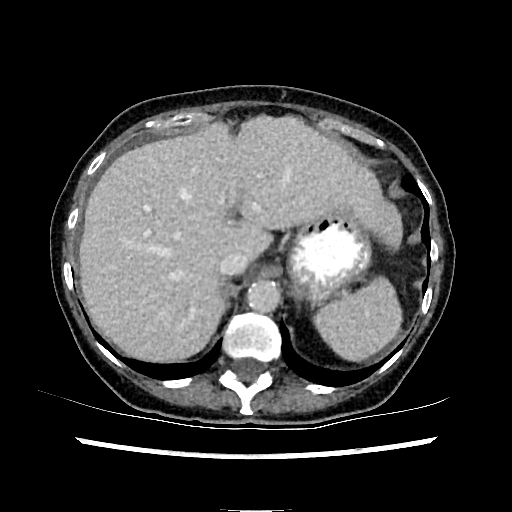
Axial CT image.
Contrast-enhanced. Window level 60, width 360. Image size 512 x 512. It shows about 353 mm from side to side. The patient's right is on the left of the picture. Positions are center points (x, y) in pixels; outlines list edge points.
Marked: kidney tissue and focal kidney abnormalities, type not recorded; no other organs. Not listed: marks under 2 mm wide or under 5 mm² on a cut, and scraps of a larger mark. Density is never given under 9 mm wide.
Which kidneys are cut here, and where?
No kidney is on this slice, which lies less than 3 cm above the level of the kidneys.
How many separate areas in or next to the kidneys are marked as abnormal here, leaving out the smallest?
None.